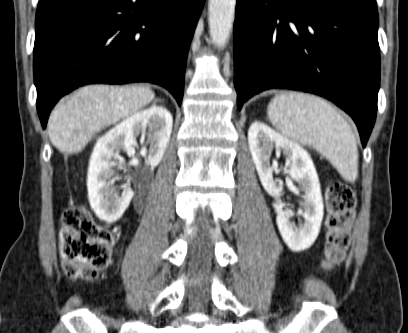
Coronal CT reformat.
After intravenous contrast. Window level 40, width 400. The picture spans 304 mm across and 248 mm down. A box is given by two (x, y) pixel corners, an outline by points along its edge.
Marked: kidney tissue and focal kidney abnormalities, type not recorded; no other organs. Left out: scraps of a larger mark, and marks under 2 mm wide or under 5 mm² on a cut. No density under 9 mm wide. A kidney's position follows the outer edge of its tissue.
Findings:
Right kidney (85, 103)-(175, 226). Left kidney (246, 119)-(326, 254).
No lesion is recorded in either kidney on this cut.